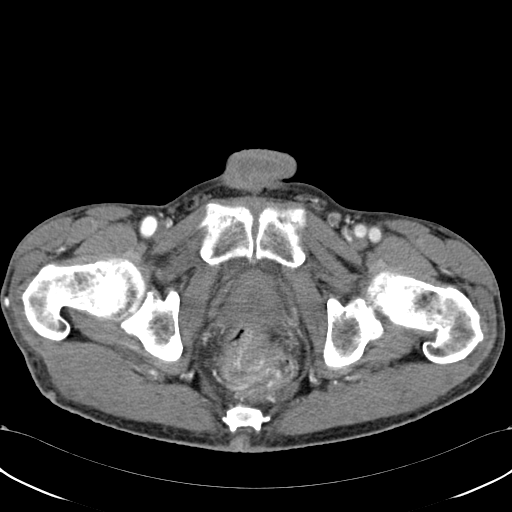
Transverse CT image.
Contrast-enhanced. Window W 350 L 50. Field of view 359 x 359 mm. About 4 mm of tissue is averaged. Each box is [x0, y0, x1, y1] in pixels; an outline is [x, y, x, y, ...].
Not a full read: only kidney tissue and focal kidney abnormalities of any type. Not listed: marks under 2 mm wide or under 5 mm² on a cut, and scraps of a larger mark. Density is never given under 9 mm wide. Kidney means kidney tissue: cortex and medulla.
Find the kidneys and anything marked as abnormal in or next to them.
This slice is about 17 cm below the level of the kidney and shows no kidney.